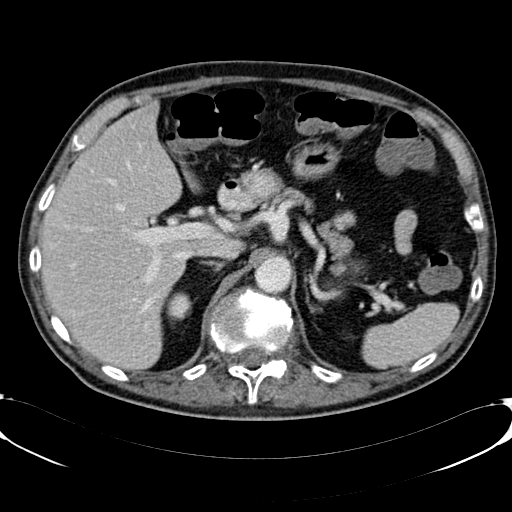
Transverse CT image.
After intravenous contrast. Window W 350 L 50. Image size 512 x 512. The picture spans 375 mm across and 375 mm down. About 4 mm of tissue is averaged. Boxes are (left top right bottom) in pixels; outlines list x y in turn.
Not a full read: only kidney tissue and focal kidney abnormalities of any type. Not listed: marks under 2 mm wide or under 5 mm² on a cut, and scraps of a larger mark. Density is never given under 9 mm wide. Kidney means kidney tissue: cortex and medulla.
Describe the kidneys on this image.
Right kidney (166 292 192 321); the slice crosses its upper third. The left kidney ends at about this level.
No focal abnormality is marked in the right kidney on this image.